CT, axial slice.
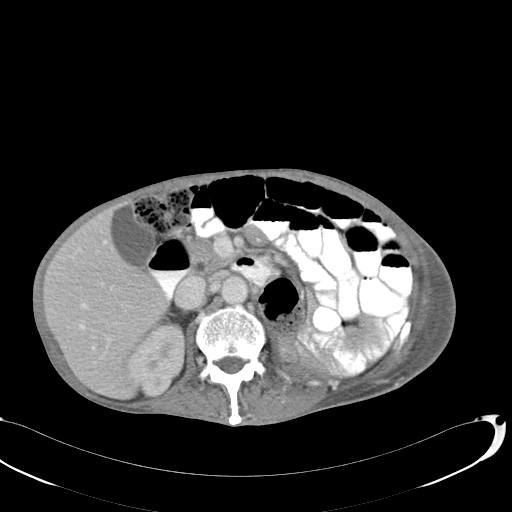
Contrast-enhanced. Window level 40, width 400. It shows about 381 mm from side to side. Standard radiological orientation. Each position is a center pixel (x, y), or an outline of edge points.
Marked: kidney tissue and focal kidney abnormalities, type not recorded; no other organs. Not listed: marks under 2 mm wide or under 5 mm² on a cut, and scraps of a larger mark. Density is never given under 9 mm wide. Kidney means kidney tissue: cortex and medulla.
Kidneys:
Right kidney tissue: outline (162, 326) (176, 326) (181, 330) (184, 339) (184, 365) (179, 370) (178, 373) (171, 379) (170, 384) (164, 392) (157, 396) (146, 396) (144, 394) (144, 389) (129, 375) (127, 371) (127, 363) (128, 359) (133, 352) (146, 337) (158, 327); the slice crosses its upper pole. The left kidney is not seen on this cut.
No abnormality is recorded in the right kidney on this cut.